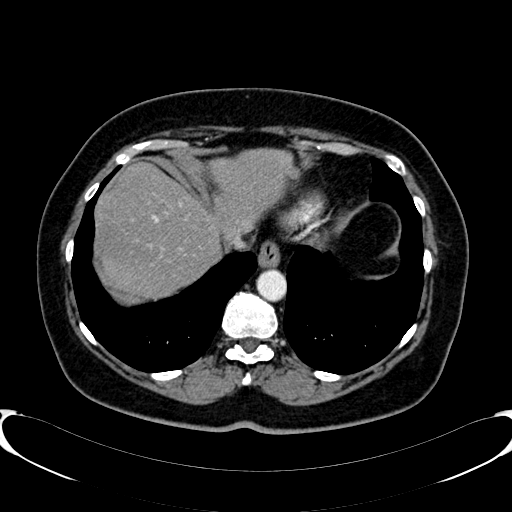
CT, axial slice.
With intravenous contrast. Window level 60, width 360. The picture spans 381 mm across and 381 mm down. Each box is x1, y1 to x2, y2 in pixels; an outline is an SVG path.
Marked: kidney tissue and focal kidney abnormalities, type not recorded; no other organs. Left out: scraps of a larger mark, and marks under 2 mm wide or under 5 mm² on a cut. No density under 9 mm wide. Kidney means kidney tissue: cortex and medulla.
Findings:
The slice lies above the level of the kidneys, by about 5 cm; no kidney tissue is cut.